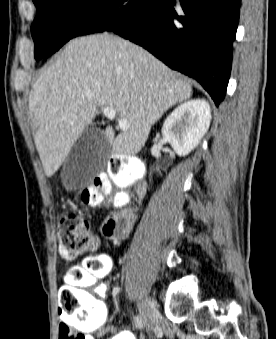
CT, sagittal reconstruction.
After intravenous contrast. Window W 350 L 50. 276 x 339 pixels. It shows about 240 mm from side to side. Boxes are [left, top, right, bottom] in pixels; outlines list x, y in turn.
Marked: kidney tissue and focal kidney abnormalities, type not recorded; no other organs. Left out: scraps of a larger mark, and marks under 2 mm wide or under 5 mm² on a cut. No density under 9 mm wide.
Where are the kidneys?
Right kidney tissue: [160, 96, 213, 159].
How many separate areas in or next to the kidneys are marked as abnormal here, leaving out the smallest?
None.
The right kidney shows no marked lesion here.